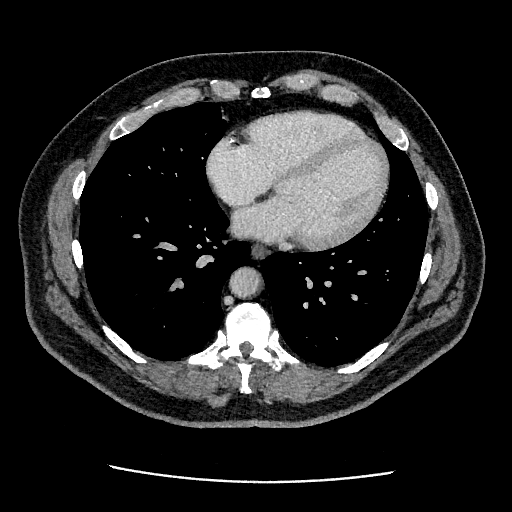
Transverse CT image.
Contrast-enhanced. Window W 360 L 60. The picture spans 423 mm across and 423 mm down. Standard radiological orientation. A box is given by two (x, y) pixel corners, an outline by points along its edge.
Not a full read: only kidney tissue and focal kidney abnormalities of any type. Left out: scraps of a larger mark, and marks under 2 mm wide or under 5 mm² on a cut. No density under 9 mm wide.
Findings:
This slice is roughly 9 cm above the level of the kidneys and shows no kidney.